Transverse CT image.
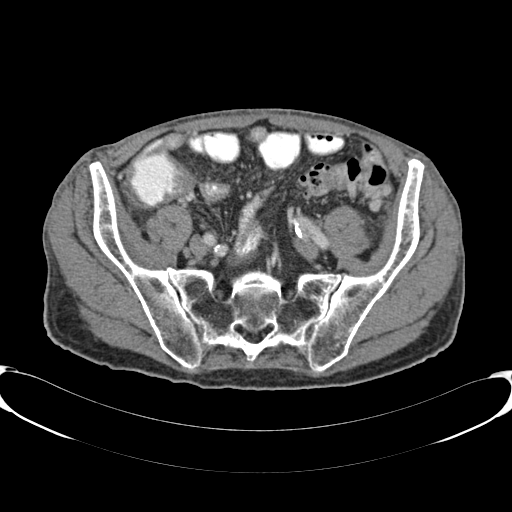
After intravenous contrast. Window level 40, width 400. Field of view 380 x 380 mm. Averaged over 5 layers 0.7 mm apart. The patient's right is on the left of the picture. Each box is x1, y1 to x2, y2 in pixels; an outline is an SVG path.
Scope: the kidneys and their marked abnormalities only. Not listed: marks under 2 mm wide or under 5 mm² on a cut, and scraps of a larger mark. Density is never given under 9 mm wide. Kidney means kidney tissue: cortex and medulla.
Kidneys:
This slice is about 11 cm below the level of the kidneys and shows no kidney.